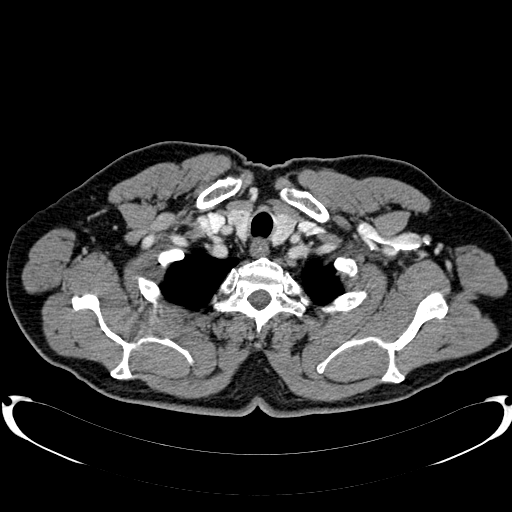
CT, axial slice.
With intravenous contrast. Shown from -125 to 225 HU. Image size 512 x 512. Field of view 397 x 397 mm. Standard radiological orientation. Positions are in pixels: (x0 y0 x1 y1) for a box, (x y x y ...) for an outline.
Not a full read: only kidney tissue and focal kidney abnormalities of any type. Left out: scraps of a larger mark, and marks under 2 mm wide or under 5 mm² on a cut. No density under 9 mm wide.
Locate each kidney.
This slice is roughly 26 cm above the level of the kidneys and shows no kidney.
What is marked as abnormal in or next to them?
None.